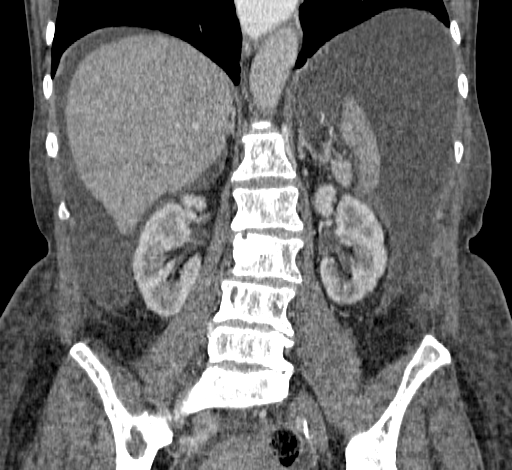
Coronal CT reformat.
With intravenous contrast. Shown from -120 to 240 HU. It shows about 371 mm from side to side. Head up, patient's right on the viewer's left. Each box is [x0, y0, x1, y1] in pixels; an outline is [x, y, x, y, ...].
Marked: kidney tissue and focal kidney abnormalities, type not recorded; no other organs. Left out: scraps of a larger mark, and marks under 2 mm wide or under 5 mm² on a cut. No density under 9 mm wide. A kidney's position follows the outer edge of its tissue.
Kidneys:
Right kidney tissue: outline [184, 197, 201, 197, 204, 201, 204, 208, 201, 211, 191, 211, 187, 207, 186, 208, 187, 211, 190, 211, 193, 215, 197, 216, 196, 219, 191, 221, 192, 223, 189, 227, 189, 240, 185, 246, 179, 246, 167, 254, 166, 261, 168, 263, 173, 264, 173, 269, 170, 272, 170, 275, 167, 278, 171, 283, 174, 283, 179, 278, 181, 271, 189, 259, 191, 259, 195, 255, 199, 255, 200, 257, 200, 271, 193, 287, 190, 289, 188, 300, 185, 303, 182, 311, 176, 317, 164, 319, 148, 308, 142, 295, 141, 289, 138, 286, 137, 281, 135, 279, 132, 263, 134, 261, 134, 255, 137, 249, 139, 237, 149, 217, 163, 205, 167, 203, 180, 203]. Left kidney tissue: in two parts, outline [322, 186, 333, 186, 334, 187, 334, 194, 335, 195, 332, 204, 332, 213, 330, 213, 328, 215, 322, 215, 320, 213, 317, 213, 317, 208, 316, 207, 317, 193, 318, 190] and outline [344, 195, 351, 195, 368, 205, 376, 217, 385, 246, 385, 255, 380, 279, 359, 302, 355, 302, 353, 304, 338, 304, 335, 302, 327, 292, 321, 275, 321, 267, 327, 257, 333, 257, 336, 261, 338, 270, 343, 271, 349, 259, 352, 259, 356, 256, 352, 254, 352, 251, 355, 249, 354, 245, 352, 241, 347, 237, 347, 233, 339, 226, 337, 226, 335, 222, 338, 220, 337, 203, 339, 199].
No focal abnormality is marked in either kidney on this image.